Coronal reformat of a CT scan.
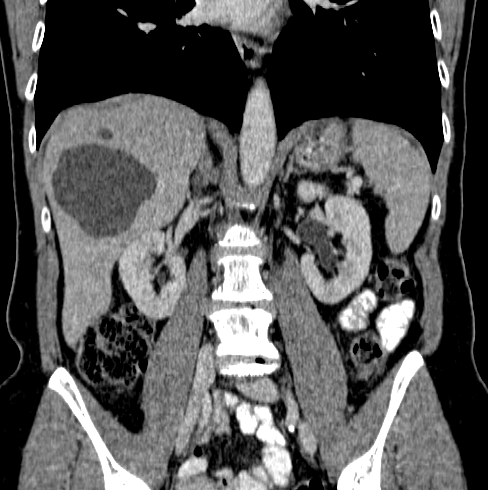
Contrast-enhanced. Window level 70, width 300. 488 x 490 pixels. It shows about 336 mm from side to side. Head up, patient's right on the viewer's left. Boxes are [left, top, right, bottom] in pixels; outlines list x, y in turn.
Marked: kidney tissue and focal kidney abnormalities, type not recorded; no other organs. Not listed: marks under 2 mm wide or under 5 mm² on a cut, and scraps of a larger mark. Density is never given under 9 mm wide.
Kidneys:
Right kidney tissue: outline [146, 233, 162, 233, 165, 238, 164, 245, 167, 249, 166, 252, 156, 257, 151, 263, 153, 269, 153, 272, 150, 273, 152, 286, 155, 293, 157, 296, 172, 280, 170, 271, 171, 264, 173, 262, 173, 257, 177, 255, 182, 257, 184, 262, 184, 283, 180, 290, 180, 295, 176, 301, 175, 307, 171, 313, 160, 320, 152, 320, 143, 313, 139, 313, 139, 310, 137, 308, 138, 306, 132, 302, 132, 297, 124, 287, 124, 282, 119, 272, 119, 262, 121, 257, 134, 241, 139, 239]. Left kidney tissue: outline [299, 183, 320, 183, 318, 187, 320, 189, 323, 189, 326, 194, 337, 194, 343, 198, 353, 198, 354, 201, 359, 204, 366, 212, 370, 222, 372, 255, 370, 258, 371, 260, 369, 263, 369, 270, 360, 287, 349, 294, 341, 302, 338, 302, 334, 305, 328, 305, 318, 300, 312, 294, 304, 278, 302, 257, 307, 253, 314, 255, 315, 264, 322, 277, 327, 281, 333, 280, 339, 272, 339, 267, 337, 264, 342, 263, 347, 257, 346, 247, 343, 245, 342, 240, 344, 236, 334, 230, 331, 226, 332, 221, 326, 213, 327, 197, 318, 196, 312, 200, 306, 200, 298, 195].
No focal abnormality is marked in either kidney on this image.